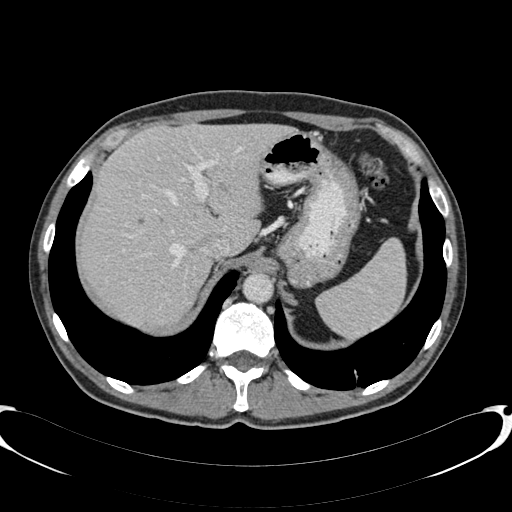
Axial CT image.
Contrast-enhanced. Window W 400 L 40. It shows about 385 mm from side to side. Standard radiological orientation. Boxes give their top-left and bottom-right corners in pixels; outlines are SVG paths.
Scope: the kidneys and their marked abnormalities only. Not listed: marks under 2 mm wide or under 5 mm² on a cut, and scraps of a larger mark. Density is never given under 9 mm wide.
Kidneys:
This slice is less than 3 cm above the level of the kidneys and shows no kidney.